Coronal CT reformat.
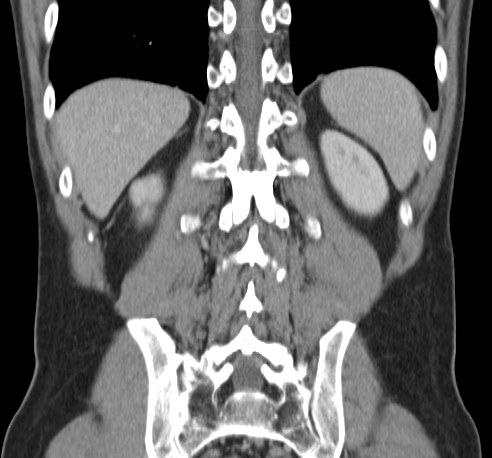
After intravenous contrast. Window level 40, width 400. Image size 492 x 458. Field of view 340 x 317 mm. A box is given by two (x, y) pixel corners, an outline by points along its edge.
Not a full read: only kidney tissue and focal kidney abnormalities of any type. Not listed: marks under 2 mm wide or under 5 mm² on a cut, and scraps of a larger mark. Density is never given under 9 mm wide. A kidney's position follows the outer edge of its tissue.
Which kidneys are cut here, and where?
Right kidney tissue: (129, 174)-(165, 225). Left kidney (319, 128)-(390, 216).
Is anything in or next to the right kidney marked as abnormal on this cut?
No. No focal abnormality is marked in the right kidney on this image.
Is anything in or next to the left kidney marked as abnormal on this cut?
No. No focal abnormality is marked in the left kidney on this image.